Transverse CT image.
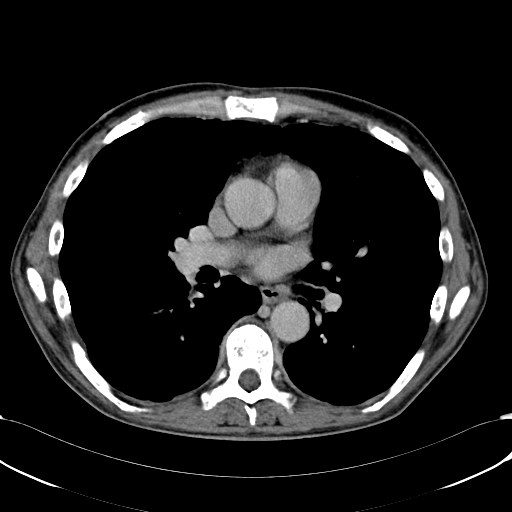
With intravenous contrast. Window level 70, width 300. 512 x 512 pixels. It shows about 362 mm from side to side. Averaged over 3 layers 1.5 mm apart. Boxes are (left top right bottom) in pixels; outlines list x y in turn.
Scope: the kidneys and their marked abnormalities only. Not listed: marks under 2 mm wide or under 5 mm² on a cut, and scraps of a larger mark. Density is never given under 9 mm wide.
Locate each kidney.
No kidney is on this slice, which lies about 13 cm above the level of the kidneys.
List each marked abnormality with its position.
None.